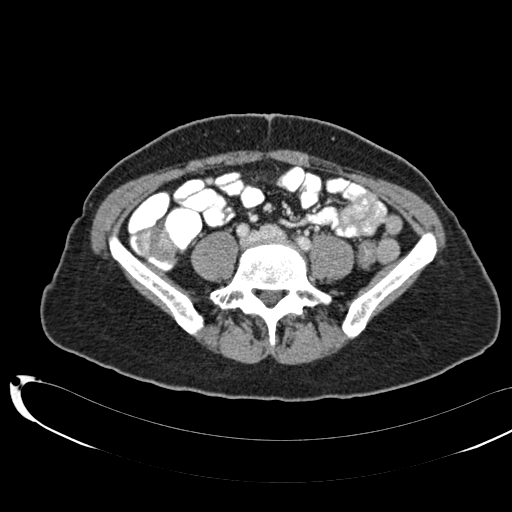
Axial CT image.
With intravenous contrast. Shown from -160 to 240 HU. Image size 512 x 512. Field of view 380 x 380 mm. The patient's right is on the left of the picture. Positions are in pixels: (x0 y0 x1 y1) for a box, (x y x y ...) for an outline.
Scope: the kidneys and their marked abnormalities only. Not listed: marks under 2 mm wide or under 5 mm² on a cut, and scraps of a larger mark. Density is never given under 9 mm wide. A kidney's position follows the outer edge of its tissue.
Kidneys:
No kidney is on this slice, which lies about 3 cm below the level of the kidneys.